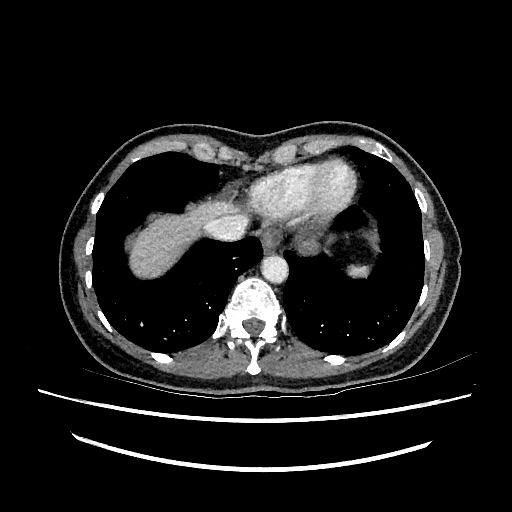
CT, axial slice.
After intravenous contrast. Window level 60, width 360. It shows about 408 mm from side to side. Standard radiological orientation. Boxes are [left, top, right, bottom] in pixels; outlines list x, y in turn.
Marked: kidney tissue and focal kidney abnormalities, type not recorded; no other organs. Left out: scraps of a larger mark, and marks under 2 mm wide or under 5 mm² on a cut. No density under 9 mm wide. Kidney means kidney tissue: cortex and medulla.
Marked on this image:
The slice lies above the level of the kidneys, by roughly 3 cm; no kidney tissue is cut.